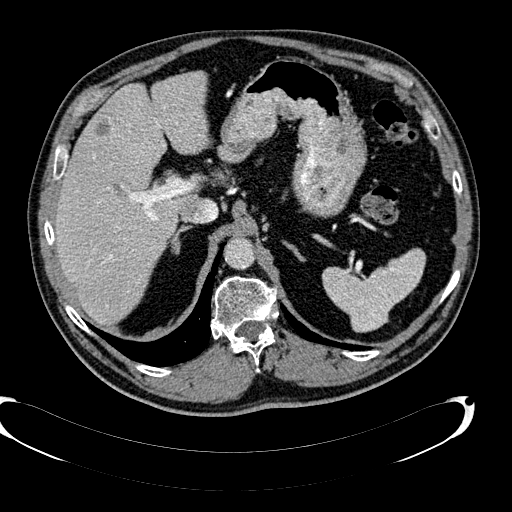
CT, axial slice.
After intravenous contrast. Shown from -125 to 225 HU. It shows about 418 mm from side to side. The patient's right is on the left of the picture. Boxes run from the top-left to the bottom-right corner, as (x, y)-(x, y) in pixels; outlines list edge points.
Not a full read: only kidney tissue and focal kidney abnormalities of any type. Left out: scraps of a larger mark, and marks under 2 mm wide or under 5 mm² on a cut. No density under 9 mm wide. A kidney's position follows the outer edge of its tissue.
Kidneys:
No kidney is on this slice, which lies less than 3 cm above the level of the kidneys.